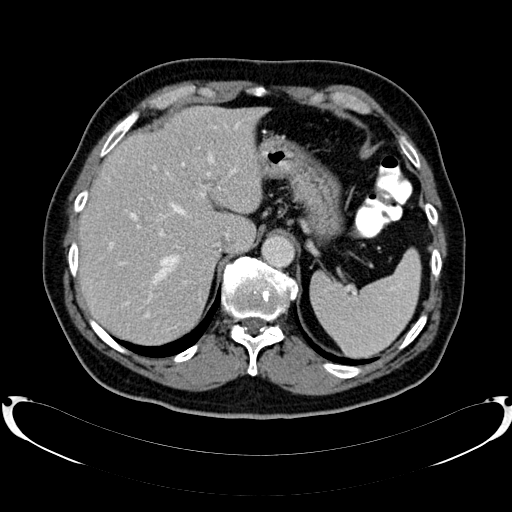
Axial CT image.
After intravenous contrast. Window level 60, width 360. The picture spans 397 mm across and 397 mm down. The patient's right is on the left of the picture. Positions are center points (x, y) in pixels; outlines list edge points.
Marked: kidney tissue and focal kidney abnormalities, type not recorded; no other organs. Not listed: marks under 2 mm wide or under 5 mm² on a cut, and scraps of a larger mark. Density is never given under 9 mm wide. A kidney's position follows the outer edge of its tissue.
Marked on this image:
No kidney is on this slice, which lies about 3 cm above the level of the kidneys.